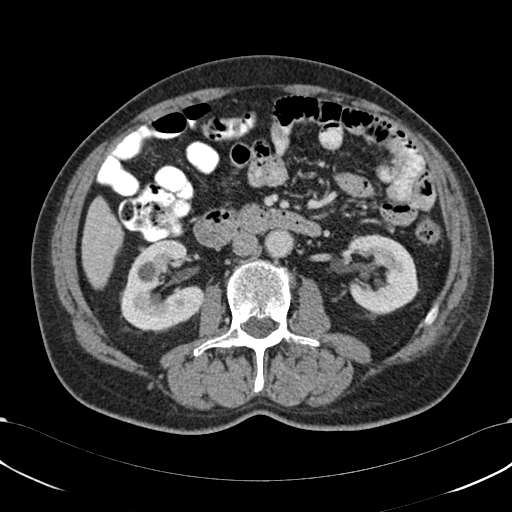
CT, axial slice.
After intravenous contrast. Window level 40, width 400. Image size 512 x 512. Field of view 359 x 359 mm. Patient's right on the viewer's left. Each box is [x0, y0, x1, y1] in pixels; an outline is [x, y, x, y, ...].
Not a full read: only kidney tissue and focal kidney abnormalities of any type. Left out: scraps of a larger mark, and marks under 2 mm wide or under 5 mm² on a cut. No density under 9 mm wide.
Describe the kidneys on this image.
The right renal parenchyma is at [121, 239, 206, 334], at the level of its interpolar region. Left kidney tissue: [345, 233, 420, 316], at the level of its interpolar region.
The right kidney has a lesion of 1.5 x 1.2 cm, anterolateral part, at [136, 260, 156, 283]; attenuation near 15 HU, close to water in density.
No lesion is recorded in the left kidney on this cut.